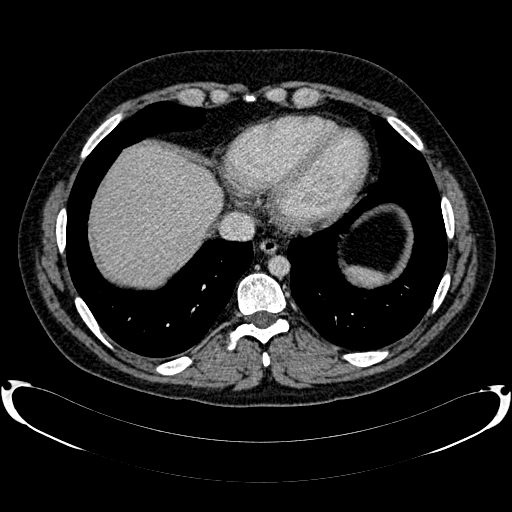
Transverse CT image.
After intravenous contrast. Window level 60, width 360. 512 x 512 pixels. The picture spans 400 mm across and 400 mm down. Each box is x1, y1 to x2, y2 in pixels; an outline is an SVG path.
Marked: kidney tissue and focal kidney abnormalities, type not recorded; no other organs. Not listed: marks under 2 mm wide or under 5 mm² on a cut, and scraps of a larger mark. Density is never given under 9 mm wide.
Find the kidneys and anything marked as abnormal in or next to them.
No kidney is on this slice, which lies about 8 cm above the level of the kidneys.